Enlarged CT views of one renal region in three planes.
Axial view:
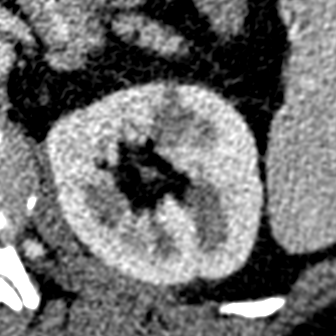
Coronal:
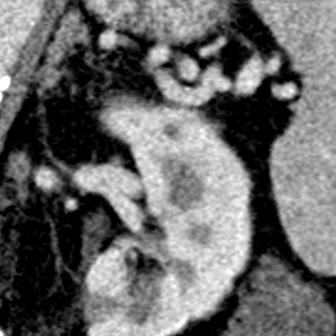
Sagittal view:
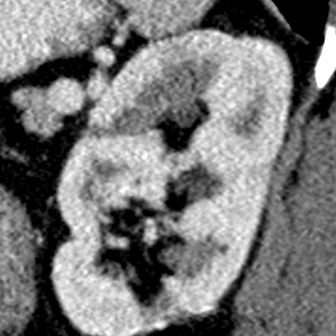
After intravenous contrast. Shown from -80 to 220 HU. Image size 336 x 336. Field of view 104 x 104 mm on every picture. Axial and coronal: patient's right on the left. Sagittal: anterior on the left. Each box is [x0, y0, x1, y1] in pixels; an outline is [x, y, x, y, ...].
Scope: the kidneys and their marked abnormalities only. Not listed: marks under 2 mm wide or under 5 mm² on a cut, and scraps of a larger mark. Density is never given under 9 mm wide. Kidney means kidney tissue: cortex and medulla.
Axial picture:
Left kidney tissue: [44, 79, 266, 292].
| Finding | Site and notes | Size | Density | Location |
|---|---|---|---|---|
| focal lesion, left kidney | anterior part | 0.5 x 0.5 cm | - | [161, 86, 182, 105] |
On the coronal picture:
Left kidney tissue: outline [118, 101, 130, 101, 146, 106, 185, 106, 203, 118, 221, 135, 226, 144, 240, 160, 251, 180, 249, 207, 252, 211, 252, 240, 249, 246, 249, 257, 245, 265, 222, 303, 211, 314, 190, 324, 172, 335, 89, 335, 85, 330, 85, 323, 88, 321, 105, 320, 110, 315, 114, 306, 113, 300, 110, 297, 103, 296, 95, 290, 87, 290, 85, 288, 85, 277, 91, 263, 110, 248, 118, 246, 123, 250, 131, 266, 139, 270, 149, 269, 153, 266, 148, 258, 151, 245, 154, 242, 160, 241, 164, 235, 151, 213, 143, 191, 143, 181, 139, 168, 134, 161, 128, 145, 111, 133, 102, 123, 102, 115, 107, 107].
| Finding | Site and notes | Size | Density | Location |
|---|---|---|---|---|
| focal lesion, left kidney | medial lower pole | 1.1 x 1.0 cm | - | [78, 288, 117, 324] |
| focal lesion, left kidney | under 5 mm on this cut | - | - | [162, 123, 180, 139] |
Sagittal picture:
Left kidney [48, 26, 297, 335].
| Finding | Site and notes | Size | Density | Location |
|---|---|---|---|---|
| focal lesion, left kidney | smaller than 5 mm in this plane | - | - | [85, 122, 103, 139] |
Axial [161, 86, 182, 105], coronal [162, 123, 180, 139] and sagittal [85, 122, 103, 139] show the same focal lesion: left kidney, anterior interpolar region, 5 x 5 x 4 mm (transverse x AP x craniocaudal).